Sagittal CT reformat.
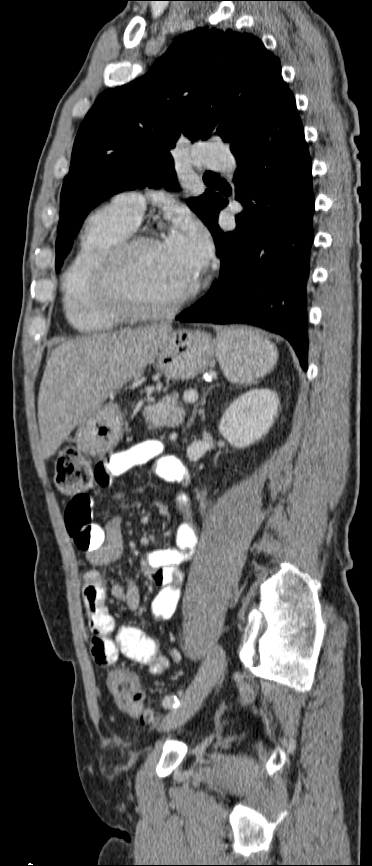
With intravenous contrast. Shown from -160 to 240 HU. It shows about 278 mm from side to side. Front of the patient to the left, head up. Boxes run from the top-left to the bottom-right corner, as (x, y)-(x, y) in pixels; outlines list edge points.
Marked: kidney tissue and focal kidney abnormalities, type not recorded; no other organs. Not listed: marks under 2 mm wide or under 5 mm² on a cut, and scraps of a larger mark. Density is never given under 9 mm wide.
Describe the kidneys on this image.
Left kidney tissue: outline (252, 389) (269, 389) (271, 391) (276, 391) (278, 397) (277, 413) (269, 425) (270, 431) (258, 441) (246, 447) (237, 447) (222, 437) (222, 433) (218, 430) (224, 416) (224, 411) (234, 399) (238, 399) (240, 395).
The left kidney shows no marked focal abnormality here.